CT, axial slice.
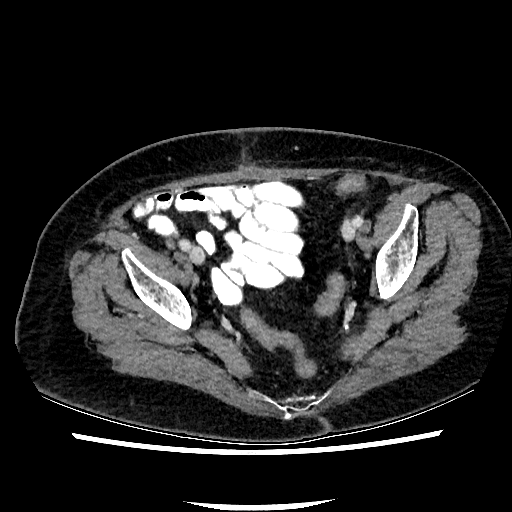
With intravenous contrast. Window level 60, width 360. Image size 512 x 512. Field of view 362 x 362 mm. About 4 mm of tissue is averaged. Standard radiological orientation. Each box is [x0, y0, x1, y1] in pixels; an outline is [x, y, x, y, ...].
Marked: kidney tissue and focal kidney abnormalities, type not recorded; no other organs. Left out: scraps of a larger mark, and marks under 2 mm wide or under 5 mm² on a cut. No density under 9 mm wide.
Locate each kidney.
The slice lies below the level of the kidneys, by roughly 11 cm; no kidney tissue is cut.
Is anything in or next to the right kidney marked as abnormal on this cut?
No.
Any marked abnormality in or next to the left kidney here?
No.